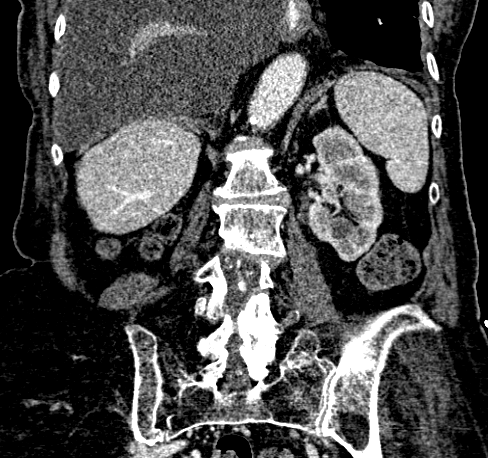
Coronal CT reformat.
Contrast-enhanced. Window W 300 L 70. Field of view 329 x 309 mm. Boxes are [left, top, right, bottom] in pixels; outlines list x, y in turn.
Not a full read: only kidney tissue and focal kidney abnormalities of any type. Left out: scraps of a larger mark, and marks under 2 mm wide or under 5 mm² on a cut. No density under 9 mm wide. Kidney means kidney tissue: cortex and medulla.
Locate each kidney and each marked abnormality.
No right kidney on this image. Left kidney tissue: outline [329, 127, 340, 127, 347, 131, 358, 142, 364, 153, 370, 158, 377, 171, 378, 187, 380, 190, 380, 200, 383, 207, 383, 217, 380, 222, 373, 244, 360, 257, 352, 262, 347, 262, 342, 259, 331, 244, 319, 238, 315, 232, 312, 229, 310, 229, 309, 211, 313, 205, 326, 206, 330, 209, 330, 211, 333, 214, 340, 215, 345, 220, 339, 222, 335, 227, 333, 237, 338, 240, 345, 239, 350, 235, 350, 222, 352, 222, 356, 218, 353, 214, 345, 207, 344, 200, 339, 198, 332, 186, 333, 183, 330, 180, 331, 177, 322, 170, 318, 161, 318, 153, 315, 148, 315, 137].
16 by 13 mm abnormality of the left kidney, lower pole, at [332, 219, 351, 241]; attenuation near 15 HU, near water density, darker than the nearby kidney tissue (about 80 HU).